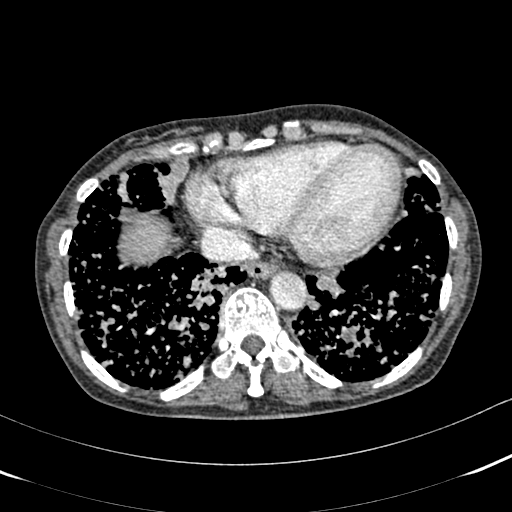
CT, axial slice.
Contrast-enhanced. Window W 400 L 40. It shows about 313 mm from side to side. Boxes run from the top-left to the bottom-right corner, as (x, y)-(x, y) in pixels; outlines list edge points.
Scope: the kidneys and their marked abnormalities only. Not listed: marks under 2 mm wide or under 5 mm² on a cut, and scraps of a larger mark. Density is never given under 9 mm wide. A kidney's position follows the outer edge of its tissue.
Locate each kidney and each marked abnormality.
No kidney is on this slice, which lies about 4 cm above the level of the kidneys.